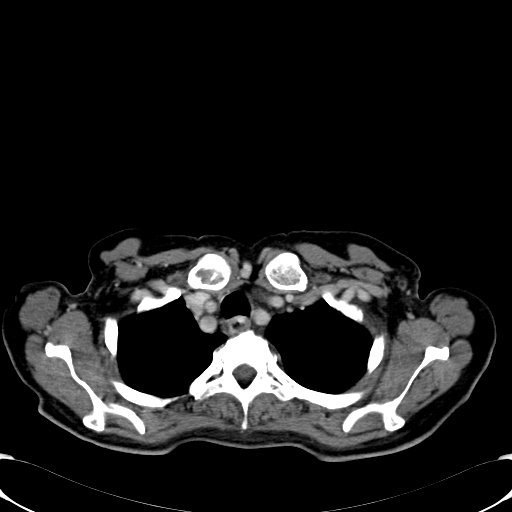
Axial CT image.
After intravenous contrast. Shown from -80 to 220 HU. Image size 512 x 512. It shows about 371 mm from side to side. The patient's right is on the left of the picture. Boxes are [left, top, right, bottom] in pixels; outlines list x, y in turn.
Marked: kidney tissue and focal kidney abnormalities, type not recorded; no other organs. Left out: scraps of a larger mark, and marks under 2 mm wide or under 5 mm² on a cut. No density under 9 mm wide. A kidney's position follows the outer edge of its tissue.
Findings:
No kidney is on this slice, which lies about 26 cm above the level of the kidneys.